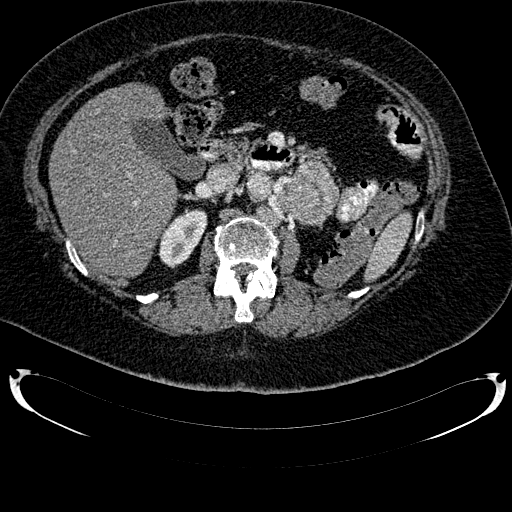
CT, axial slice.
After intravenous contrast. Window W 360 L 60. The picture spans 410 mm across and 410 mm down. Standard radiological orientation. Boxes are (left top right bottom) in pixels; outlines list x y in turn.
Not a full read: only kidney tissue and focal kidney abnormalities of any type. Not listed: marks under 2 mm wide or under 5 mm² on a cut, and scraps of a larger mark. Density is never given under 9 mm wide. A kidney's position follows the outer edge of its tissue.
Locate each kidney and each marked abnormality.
Right kidney tissue: outline (193 212 200 212 205 215 206 226 204 231 201 233 198 240 191 249 189 255 185 259 181 262 167 264 161 254 161 241 163 235 176 219). The left kidney is not seen on this cut.
No focal abnormality is marked in the right kidney on this image.